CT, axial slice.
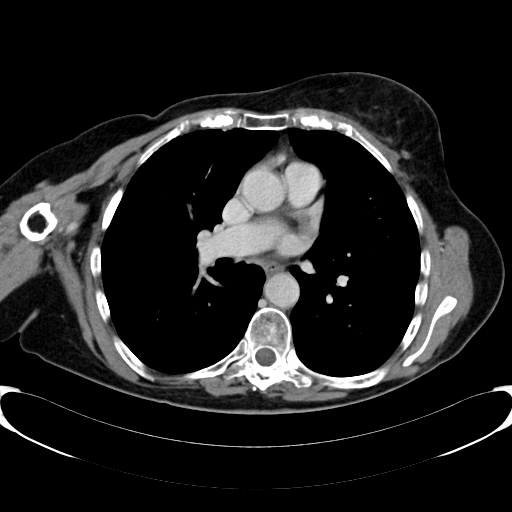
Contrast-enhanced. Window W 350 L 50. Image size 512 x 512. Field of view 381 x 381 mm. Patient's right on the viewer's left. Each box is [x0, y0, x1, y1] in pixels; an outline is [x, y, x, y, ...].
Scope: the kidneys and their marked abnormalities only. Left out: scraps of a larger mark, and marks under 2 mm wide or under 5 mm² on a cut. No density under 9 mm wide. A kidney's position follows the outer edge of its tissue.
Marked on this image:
The slice lies above the level of the kidneys, by about 9 cm; no kidney tissue is cut.